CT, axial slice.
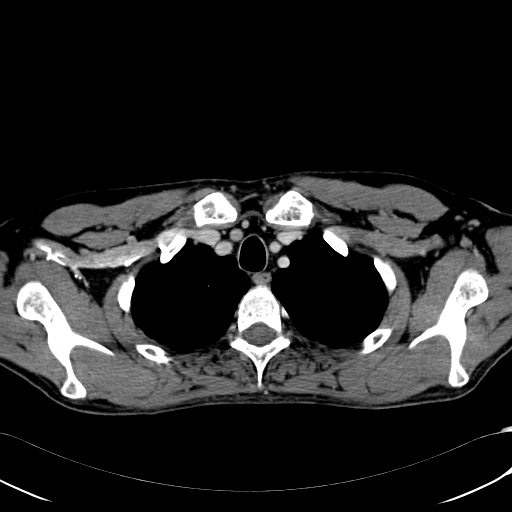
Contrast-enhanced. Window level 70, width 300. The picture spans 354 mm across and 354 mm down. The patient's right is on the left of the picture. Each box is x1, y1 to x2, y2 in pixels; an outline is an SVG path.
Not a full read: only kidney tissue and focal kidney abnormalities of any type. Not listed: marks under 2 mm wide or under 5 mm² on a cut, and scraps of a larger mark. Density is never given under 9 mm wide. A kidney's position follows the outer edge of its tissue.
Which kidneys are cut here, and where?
This slice is roughly 27 cm above the level of the kidneys and shows no kidney.
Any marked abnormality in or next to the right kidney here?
No.
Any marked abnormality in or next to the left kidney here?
No.